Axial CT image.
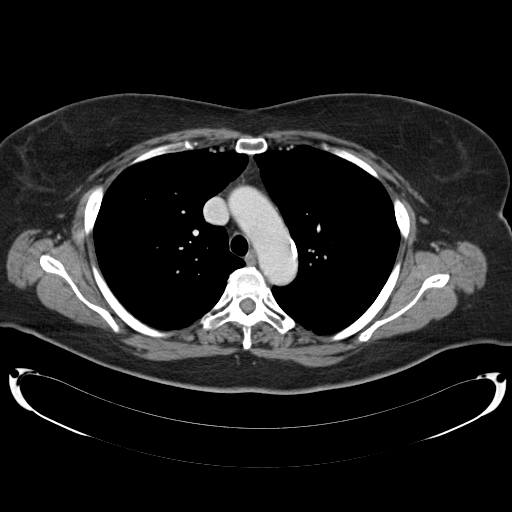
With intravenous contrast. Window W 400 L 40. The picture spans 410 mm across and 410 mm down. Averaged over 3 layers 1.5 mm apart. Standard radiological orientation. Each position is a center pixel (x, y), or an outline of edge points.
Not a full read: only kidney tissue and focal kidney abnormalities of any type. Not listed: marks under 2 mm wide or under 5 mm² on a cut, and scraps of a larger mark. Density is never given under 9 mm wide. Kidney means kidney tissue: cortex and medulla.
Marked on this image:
The slice lies above the level of the kidney, by about 25 cm; no kidney tissue is cut.